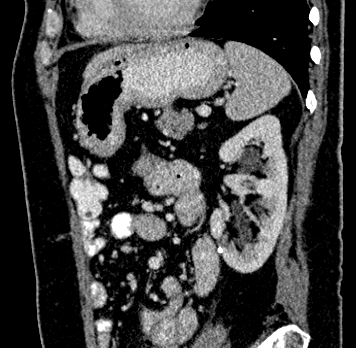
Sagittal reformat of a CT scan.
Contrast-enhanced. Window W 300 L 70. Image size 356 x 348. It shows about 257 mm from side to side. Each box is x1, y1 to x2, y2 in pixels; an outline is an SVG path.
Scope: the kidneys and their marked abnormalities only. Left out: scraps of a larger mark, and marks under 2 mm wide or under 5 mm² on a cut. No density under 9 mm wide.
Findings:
Left kidney tissue: in two parts, outline M217 208H220L224 211L226 232L230 243L223 239H215L211 236L210 231L211 215Z and outline M265 115H273L280 120L281 135L284 143V150L286 153L288 166L287 211L281 227L277 244L273 252L259 269L252 273H242L227 265L223 258V249H227L232 246L237 251L241 252L243 242L248 241L253 244L258 241L256 235L260 229V214H267L269 211L258 203L259 196L250 186L246 184V181L252 179H266L268 177L266 175V162L268 160L263 155V143L255 137L251 139L245 147L237 154L236 161L225 162L220 159L218 153L220 146L224 142L230 139L255 119Z.
Focal lesion of the left kidney, anterior lower pole, 11 x 6 mm, at x1=216 y1=238 x2=233 y2=250.